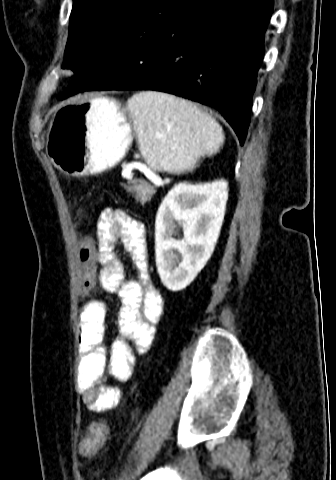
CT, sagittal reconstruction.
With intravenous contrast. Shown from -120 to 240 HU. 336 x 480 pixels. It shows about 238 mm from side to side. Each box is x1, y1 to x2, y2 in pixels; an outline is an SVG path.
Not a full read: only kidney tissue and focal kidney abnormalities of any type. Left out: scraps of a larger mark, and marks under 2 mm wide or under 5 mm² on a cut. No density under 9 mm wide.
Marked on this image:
Left kidney tissue: x1=153 y1=178 x2=229 y2=293.
The left kidney shows no marked focal abnormality here.